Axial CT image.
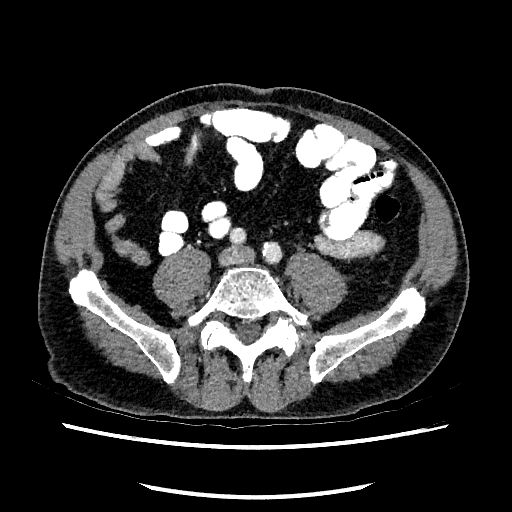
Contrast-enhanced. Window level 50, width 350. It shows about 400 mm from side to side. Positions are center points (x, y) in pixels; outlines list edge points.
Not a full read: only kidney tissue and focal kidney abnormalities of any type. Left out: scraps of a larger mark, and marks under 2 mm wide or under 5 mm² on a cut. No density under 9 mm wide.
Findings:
The slice lies below the level of the kidneys, by about 5 cm; no kidney tissue is cut.